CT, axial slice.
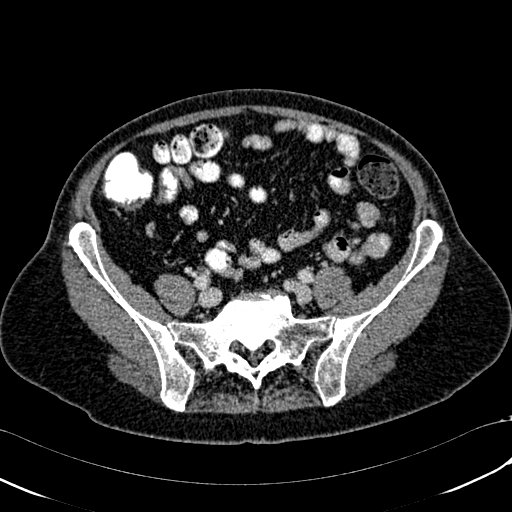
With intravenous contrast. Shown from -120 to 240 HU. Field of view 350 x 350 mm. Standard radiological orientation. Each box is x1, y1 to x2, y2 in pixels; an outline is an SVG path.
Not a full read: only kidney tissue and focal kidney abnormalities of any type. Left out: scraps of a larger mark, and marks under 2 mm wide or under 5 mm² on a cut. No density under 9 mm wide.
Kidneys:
This slice is about 6 cm below the level of the kidneys and shows no kidney.